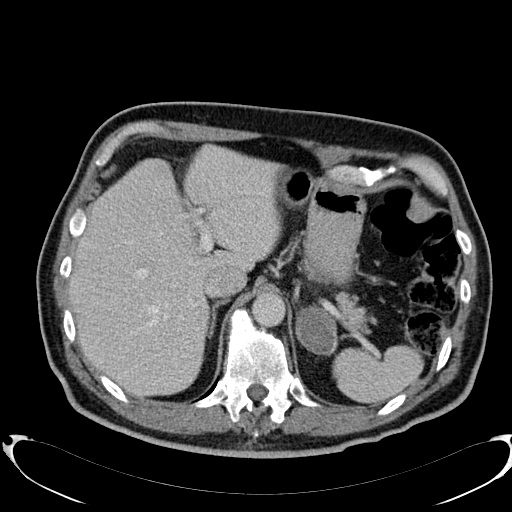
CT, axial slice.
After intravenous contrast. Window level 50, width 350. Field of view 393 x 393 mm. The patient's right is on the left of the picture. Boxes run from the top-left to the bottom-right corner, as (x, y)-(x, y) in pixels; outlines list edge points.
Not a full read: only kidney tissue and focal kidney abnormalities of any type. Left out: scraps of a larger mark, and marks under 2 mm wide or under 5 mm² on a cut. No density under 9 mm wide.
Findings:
No kidney is on this slice, which lies roughly 3 cm above the level of the kidneys.